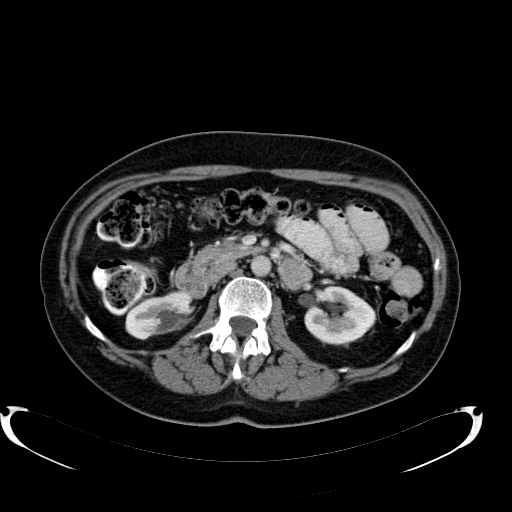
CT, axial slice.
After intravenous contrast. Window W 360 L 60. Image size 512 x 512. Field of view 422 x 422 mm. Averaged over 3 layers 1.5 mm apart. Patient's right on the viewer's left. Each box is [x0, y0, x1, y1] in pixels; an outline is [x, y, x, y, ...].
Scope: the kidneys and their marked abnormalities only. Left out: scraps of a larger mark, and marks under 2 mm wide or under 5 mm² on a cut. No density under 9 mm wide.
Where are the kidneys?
Right kidney tissue: [124, 290, 192, 342], cut through its lower third. Left kidney tissue: [303, 284, 378, 347], cut through its middle third.
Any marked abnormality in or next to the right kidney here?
No. No focal abnormality is recorded in the right kidney on this cut.
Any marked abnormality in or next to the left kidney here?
No. The left kidney shows no marked focal abnormality here.